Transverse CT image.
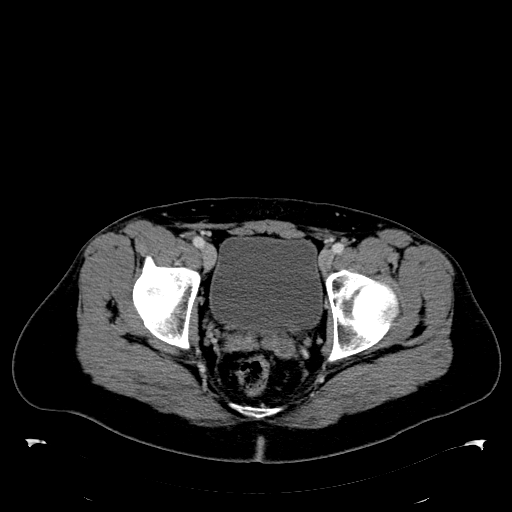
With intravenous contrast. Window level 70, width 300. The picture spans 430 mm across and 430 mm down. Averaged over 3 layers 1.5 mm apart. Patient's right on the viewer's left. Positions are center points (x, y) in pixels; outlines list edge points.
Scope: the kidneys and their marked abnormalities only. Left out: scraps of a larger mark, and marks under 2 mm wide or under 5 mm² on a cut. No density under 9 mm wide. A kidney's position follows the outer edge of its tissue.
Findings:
The slice lies below the level of the kidneys, by roughly 19 cm; no kidney tissue is cut.